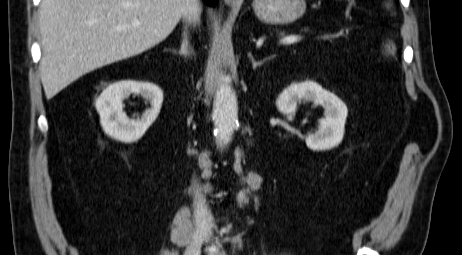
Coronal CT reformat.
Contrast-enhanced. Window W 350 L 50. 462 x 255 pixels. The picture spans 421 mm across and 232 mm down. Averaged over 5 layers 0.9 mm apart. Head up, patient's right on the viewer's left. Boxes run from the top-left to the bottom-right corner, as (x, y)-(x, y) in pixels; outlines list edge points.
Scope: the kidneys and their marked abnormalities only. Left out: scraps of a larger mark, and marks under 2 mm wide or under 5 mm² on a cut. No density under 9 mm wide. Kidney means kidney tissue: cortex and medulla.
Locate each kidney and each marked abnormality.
Right kidney (93, 78)-(165, 145). Left kidney tissue: (275, 79)-(350, 152).
No focal abnormality is marked in either kidney on this image.